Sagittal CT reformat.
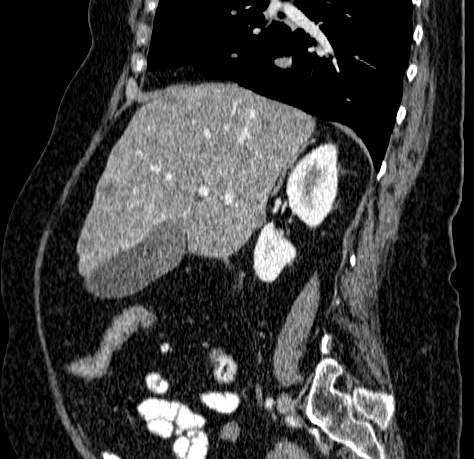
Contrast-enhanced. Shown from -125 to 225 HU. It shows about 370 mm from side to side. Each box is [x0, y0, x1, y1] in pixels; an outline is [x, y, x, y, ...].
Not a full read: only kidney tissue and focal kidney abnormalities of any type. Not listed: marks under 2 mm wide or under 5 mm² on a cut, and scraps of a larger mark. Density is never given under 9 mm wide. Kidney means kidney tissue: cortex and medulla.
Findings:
Right kidney tissue: in two parts, outline [269, 223, 274, 223, 273, 226, 276, 231, 281, 234, 286, 240, 293, 244, 296, 248, 296, 257, 292, 263, 290, 263, 280, 272, 278, 278, 274, 282, 262, 282, 255, 271, 255, 248, 261, 232] and outline [324, 144, 332, 144, 337, 152, 337, 195, 335, 197, 332, 211, 325, 218, 321, 225, 316, 228, 310, 228, 305, 223, 303, 223, 300, 218, 292, 211, 291, 205, 289, 203, 287, 186, 290, 175, 294, 172, 294, 170, 300, 163, 319, 146, 322, 146].
No lesion is recorded in the right kidney on this cut.